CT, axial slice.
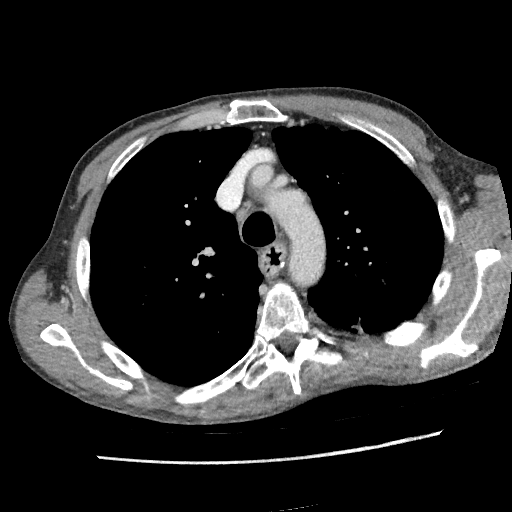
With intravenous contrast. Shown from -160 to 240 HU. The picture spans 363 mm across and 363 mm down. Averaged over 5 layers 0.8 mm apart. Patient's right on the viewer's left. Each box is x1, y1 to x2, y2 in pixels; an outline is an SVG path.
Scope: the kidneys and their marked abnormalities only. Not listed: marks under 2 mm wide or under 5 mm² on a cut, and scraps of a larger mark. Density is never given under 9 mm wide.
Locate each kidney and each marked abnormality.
The slice lies above the level of the kidneys, by roughly 15 cm; no kidney tissue is cut.